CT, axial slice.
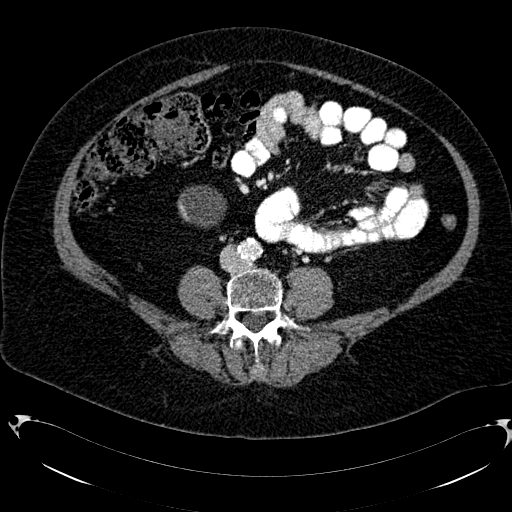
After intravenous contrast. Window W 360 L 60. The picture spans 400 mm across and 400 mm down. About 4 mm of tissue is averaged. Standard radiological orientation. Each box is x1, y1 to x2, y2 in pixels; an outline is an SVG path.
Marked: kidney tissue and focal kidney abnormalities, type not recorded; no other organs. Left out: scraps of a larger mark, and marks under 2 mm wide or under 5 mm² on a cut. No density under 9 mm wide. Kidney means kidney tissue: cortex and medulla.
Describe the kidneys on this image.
On the right, this cut meets only the abnormality; it joins the kidney tissue on other slices. The left kidney is not seen on this cut.
35 mm abnormality of the right kidney, at x1=181 y1=185 x2=226 y2=226; attenuation near 5 HU, close to water in density.